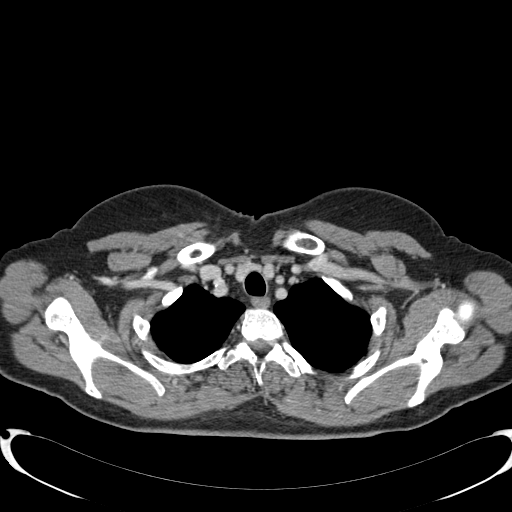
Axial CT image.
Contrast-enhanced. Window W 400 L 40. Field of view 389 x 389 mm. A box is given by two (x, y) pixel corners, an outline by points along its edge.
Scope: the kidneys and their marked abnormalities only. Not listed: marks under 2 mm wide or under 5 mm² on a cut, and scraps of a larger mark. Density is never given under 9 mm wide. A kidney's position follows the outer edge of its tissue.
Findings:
No kidney is on this slice, which lies roughly 23 cm above the level of the kidneys.